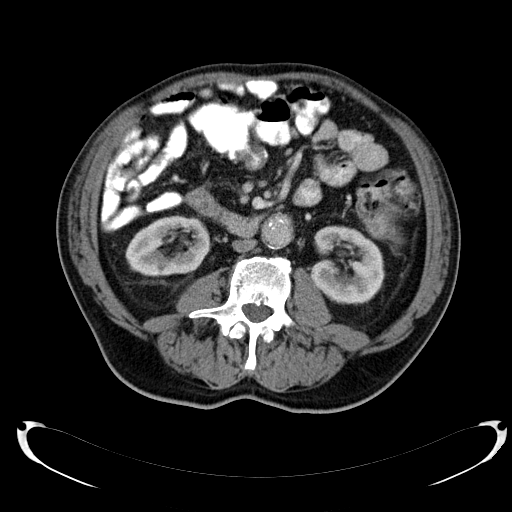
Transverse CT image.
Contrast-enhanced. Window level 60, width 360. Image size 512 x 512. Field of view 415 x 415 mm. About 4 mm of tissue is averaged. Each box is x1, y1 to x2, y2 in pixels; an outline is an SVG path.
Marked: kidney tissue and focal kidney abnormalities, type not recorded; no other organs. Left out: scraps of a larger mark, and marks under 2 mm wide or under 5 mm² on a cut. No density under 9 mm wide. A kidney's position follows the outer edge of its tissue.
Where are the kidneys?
Right kidney tissue: outline M173 216H182L196 220L206 228L210 236V242L208 251L201 264L191 273L171 274L159 277L147 276L139 272L133 271L129 266L127 251L134 236L155 221Z. Left kidney tissue: outline M331 226L355 229L356 231L363 234L366 238L370 239L379 248L382 257V263L384 264V280L382 281L380 290L376 293L373 299L363 303L337 302L329 299L326 295H324L318 289L315 282L313 281V265L321 262L322 260H329L334 267L338 269V274L343 278L347 279L351 278L354 275V272L350 263L360 261L361 258L358 249L350 246L346 242H340L339 246H335L331 252L327 254L320 253L315 242L316 233L324 227Z.
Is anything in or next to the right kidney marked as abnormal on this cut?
No. The right kidney shows no marked lesion here.
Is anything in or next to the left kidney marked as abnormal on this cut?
No. No focal abnormality is marked in the left kidney on this image.